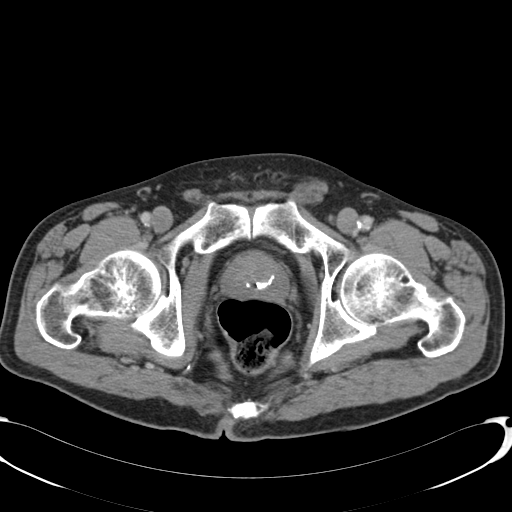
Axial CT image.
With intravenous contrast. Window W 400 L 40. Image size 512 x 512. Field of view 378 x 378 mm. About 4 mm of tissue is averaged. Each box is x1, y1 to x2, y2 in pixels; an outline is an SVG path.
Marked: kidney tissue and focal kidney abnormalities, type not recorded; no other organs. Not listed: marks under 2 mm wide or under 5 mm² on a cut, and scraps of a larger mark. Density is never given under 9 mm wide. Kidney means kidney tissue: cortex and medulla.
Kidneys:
The slice lies below the level of the kidneys, by about 15 cm; no kidney tissue is cut.